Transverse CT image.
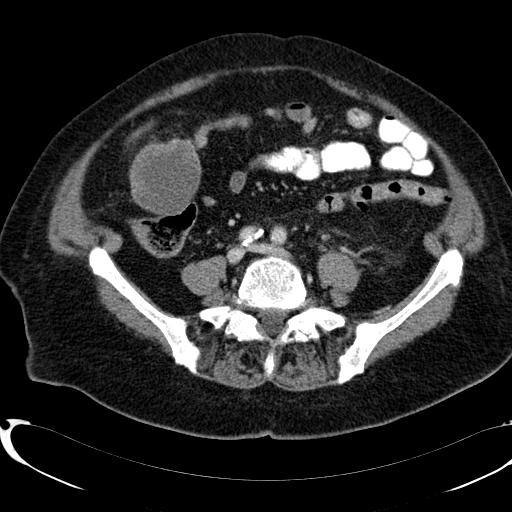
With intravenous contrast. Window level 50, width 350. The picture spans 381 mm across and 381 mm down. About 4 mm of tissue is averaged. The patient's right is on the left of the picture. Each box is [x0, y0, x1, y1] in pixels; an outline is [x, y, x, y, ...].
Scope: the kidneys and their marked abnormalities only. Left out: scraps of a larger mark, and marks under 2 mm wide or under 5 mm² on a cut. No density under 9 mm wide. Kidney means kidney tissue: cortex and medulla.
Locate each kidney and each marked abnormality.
No kidney is on this slice, which lies less than 3 cm below the level of the kidneys.